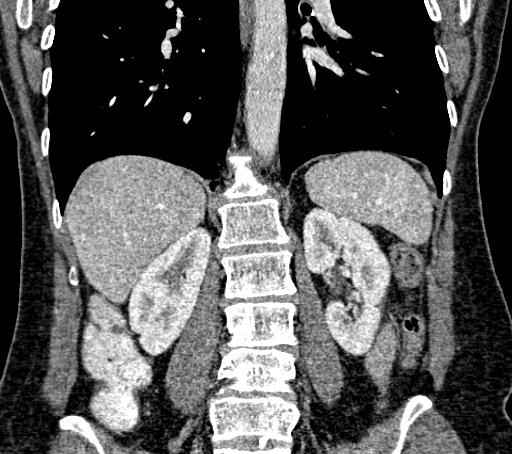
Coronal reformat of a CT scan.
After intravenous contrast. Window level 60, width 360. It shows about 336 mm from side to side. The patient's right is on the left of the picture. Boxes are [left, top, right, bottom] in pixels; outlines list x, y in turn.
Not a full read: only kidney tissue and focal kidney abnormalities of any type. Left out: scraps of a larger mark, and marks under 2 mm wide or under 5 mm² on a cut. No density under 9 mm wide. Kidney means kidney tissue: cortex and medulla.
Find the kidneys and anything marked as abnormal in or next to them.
Right kidney [126, 225, 213, 357]. Left kidney [302, 206, 393, 356].
No lesion is recorded in either kidney on this cut.